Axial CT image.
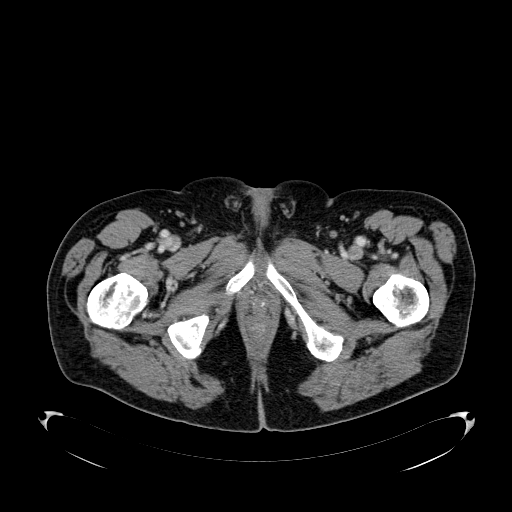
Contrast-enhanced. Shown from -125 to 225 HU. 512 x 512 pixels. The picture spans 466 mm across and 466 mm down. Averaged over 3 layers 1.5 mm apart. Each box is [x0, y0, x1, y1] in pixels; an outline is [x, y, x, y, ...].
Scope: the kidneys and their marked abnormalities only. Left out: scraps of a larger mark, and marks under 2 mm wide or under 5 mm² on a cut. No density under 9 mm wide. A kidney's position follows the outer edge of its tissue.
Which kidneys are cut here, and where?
No kidney is on this slice, which lies roughly 26 cm below the level of the kidneys.
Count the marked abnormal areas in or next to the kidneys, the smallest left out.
None.